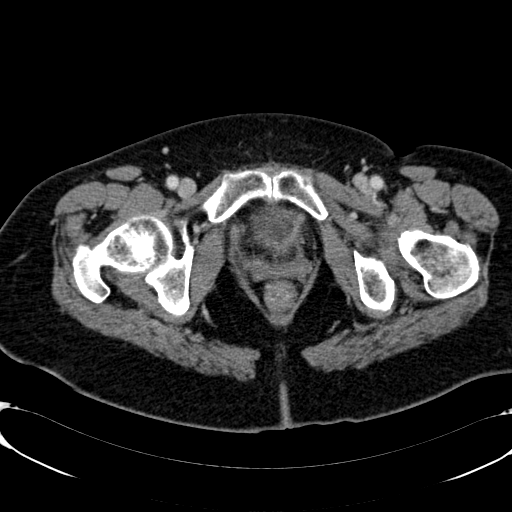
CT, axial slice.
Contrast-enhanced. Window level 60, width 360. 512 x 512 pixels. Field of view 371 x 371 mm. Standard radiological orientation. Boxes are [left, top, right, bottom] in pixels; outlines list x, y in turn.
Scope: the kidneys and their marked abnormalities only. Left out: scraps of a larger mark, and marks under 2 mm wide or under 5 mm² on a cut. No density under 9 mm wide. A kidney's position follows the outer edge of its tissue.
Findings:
No kidney is on this slice, which lies about 18 cm below the level of the kidneys.